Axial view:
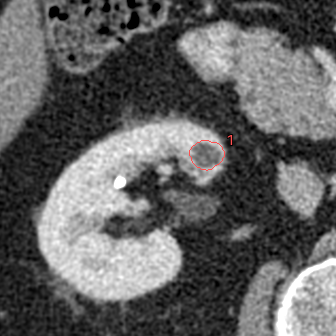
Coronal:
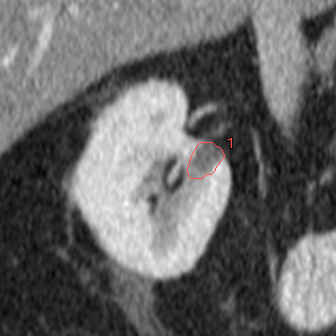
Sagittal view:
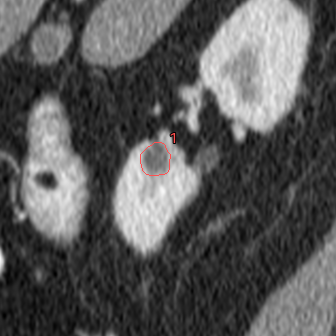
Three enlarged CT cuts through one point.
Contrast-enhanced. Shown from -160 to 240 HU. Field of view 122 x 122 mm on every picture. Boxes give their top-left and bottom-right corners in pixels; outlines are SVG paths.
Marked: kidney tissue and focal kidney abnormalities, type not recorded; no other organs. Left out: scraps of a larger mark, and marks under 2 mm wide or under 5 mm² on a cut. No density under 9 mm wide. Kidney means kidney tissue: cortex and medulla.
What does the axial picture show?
Right kidney tissue: outline M153 119H178L180 121H189L191 123L203 125L215 132L223 142L221 146L208 142H202L193 148L191 155L194 162L202 168H211L218 163L221 158L225 159V165L221 174L210 185H199L191 175V169L188 162L186 169L175 157H170L146 168L134 176L123 187L132 198V203L121 214L114 215L102 225L104 234L114 238H139L157 228H162L174 238L183 252V267L172 280L155 289L144 291L134 297L120 302L95 300L83 291L77 289L58 274L53 269L49 261L40 252L38 248V218L45 202L49 198V194L55 186V181L68 166L82 157L101 140L109 136H119Z, at the level of its mid portion.
1. Lesion of the right kidney, anteromedial part, 1.2 x 1.0 cm, mean about 20 HU, darker than the nearby kidney tissue (about 125 HU).
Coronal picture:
Right kidney tissue: outline M147 82H172L181 86L185 92L187 100V121L185 129L193 139L203 141L193 156L189 167L190 175L193 177H201L206 173H210L214 170L216 164L222 159L228 162L231 170L232 187L227 204L214 225L204 247L202 257L176 277L139 276L109 259L98 242L97 235L81 217L71 187L76 179L92 125L102 112L103 108L113 103L128 91Z.
1. Lesion of the right kidney, medial part, 1.4 x 1.0 cm.
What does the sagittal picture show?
Right kidney tissue: in two parts, outline M141 141H153L152 147L143 154L142 160L146 172L152 174L163 173L167 170L169 155L181 156L185 158L191 168L197 170L199 181V189L196 194L181 208L172 225L154 249L146 256L139 255L122 236L114 207V199L121 175V166L136 145Z and outline M246 0H288L293 6L299 8L304 13L310 25L306 68L299 82L294 107L279 123L265 132L253 131L243 123L234 119H227L220 110L218 96L208 90L200 80V55L205 49L207 42L229 18L232 12Z.
1. 1.2 x 1.1 cm lesion of the right kidney.
Axial x1=189 y1=140 x2=225 y2=171, coronal x1=187 y1=142 x2=225 y2=179 and sagittal x1=140 y1=142 x2=171 y2=176 show the same lesion: right kidney, anteromedial part, at the junction of the lower pole and mid portion, 12 mm wide, 10 mm deep and 12 mm tall on these cuts.